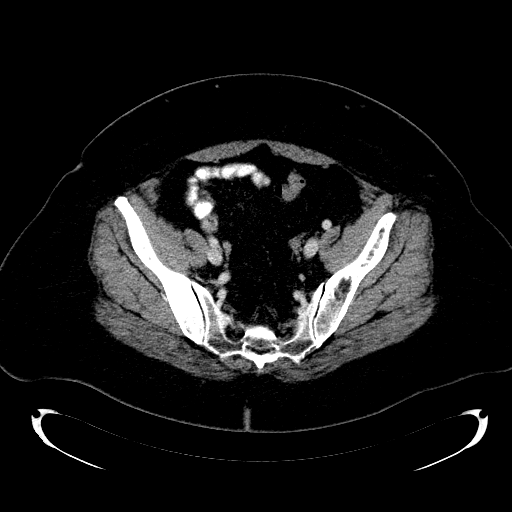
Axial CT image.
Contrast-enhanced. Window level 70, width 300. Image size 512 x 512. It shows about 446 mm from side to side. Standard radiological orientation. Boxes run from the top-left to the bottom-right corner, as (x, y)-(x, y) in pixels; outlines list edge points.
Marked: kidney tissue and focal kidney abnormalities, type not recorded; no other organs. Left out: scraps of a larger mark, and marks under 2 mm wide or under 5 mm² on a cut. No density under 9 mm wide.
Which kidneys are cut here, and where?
The slice lies below the level of the kidneys, by roughly 9 cm; no kidney tissue is cut.
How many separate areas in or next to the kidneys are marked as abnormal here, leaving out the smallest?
None.